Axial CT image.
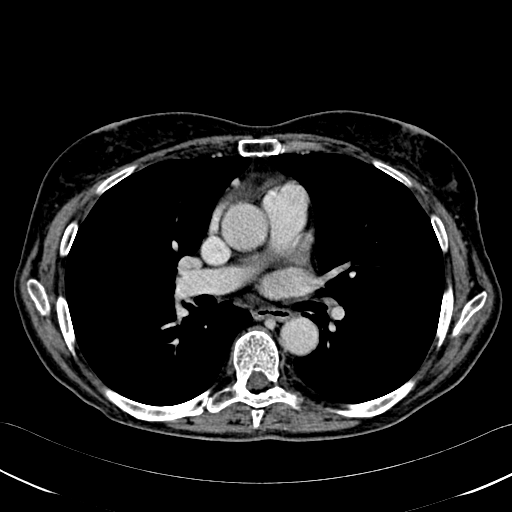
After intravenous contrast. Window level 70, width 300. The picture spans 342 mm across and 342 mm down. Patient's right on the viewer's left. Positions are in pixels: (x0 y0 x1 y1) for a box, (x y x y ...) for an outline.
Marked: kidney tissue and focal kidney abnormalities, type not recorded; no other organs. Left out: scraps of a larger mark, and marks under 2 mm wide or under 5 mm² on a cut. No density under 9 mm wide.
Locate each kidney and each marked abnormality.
This slice is about 14 cm above the level of the kidneys and shows no kidney.